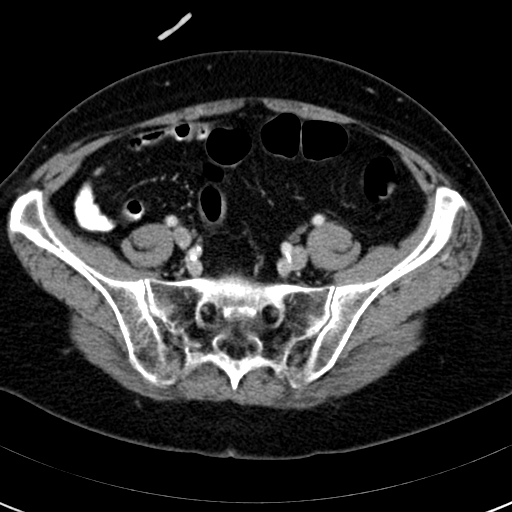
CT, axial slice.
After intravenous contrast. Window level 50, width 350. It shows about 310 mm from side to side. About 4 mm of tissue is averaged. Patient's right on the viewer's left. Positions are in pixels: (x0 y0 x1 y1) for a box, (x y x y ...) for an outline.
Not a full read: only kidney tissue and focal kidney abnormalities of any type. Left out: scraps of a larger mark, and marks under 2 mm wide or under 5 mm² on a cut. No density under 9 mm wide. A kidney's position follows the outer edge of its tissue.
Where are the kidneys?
This slice is about 11 cm below the level of the kidneys and shows no kidney.
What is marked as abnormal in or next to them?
None.